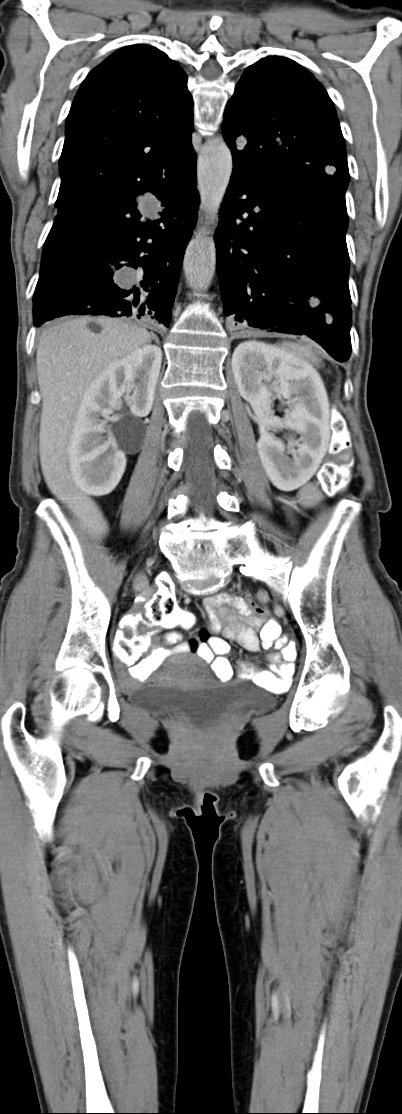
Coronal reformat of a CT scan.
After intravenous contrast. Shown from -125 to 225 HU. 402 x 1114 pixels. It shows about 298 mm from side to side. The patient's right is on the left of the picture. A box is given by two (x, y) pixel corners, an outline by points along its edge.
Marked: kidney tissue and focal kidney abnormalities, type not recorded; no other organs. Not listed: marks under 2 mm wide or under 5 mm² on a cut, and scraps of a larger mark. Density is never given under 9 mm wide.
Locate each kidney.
Right kidney tissue: outline (148, 345) (158, 347) (162, 352) (162, 364) (160, 368) (159, 377) (156, 383) (155, 399) (153, 402) (153, 406) (149, 412) (144, 414) (137, 414) (131, 410) (124, 399) (121, 401) (120, 411) (117, 411) (115, 413) (116, 419) (109, 422) (107, 424) (107, 427) (117, 438) (118, 446) (125, 453) (125, 471) (119, 483) (109, 494) (102, 497) (94, 496) (87, 493) (81, 488) (71, 474) (69, 467) (69, 442) (72, 437) (72, 431) (78, 414) (81, 399) (89, 384) (110, 363). Left kidney tissue: outline (245, 342) (263, 342) (289, 352) (318, 372) (326, 388) (327, 399) (330, 408) (330, 444) (326, 450) (325, 458) (316, 471) (315, 475) (295, 491) (282, 491) (277, 488) (268, 478) (260, 460) (258, 451) (260, 433) (258, 425) (253, 417) (249, 404) (244, 399) (240, 388) (235, 380) (232, 368) (232, 357) (234, 351).
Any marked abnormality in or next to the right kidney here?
No. The right kidney shows no marked lesion here.
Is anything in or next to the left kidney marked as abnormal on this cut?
No. The left kidney shows no marked lesion here.